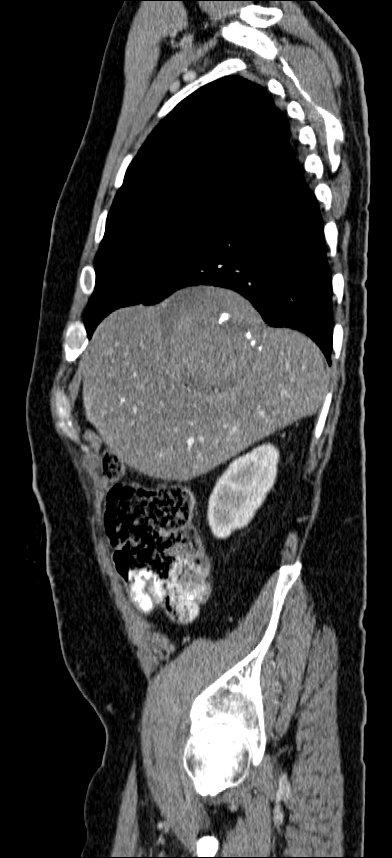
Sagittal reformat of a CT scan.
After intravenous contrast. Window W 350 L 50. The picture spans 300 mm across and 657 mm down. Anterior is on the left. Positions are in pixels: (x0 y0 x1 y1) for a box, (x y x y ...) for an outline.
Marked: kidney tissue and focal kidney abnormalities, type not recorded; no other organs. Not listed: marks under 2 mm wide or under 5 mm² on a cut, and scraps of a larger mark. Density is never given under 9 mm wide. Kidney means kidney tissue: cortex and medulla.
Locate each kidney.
Right kidney (207 443 280 539).
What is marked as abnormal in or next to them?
No focal abnormality is marked in the right kidney on this image.